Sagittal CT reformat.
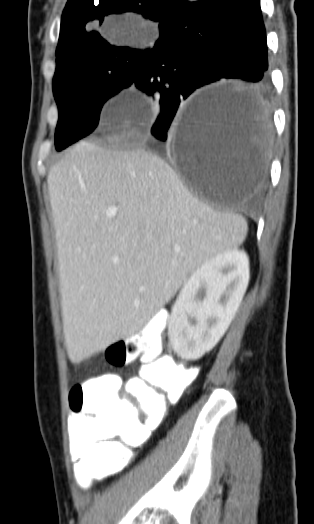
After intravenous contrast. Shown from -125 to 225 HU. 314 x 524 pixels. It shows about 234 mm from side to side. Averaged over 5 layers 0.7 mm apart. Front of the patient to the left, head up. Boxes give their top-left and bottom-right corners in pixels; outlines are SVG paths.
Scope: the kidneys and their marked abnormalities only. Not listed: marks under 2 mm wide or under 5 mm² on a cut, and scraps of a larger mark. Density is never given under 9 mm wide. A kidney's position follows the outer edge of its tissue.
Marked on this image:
The right renal parenchyma is at x1=167 y1=248 x2=251 y2=362.
The right kidney shows no marked lesion here.